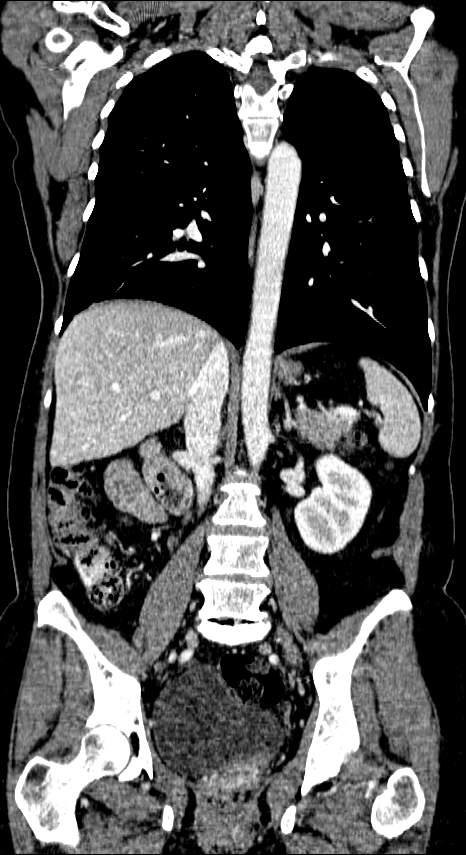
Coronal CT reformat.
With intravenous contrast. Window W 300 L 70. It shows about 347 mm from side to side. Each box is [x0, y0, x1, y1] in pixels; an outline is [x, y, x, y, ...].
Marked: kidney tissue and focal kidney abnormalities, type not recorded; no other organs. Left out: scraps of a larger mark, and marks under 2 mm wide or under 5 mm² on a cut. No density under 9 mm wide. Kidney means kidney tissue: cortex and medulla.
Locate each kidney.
No right kidney on this image. The left renal parenchyma is at [292, 452, 374, 556].
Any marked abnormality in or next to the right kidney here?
No.
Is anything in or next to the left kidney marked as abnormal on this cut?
No. The left kidney shows no marked lesion here.